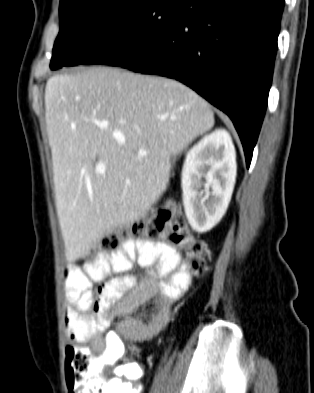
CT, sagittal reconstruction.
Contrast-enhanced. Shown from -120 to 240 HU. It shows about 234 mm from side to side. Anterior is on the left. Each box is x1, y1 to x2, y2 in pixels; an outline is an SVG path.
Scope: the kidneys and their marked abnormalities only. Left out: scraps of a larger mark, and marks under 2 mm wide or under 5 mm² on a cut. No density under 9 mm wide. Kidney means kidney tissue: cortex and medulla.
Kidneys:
Right kidney tissue: x1=180 y1=127 x2=239 y2=236.
No focal abnormality is marked in the right kidney on this image.